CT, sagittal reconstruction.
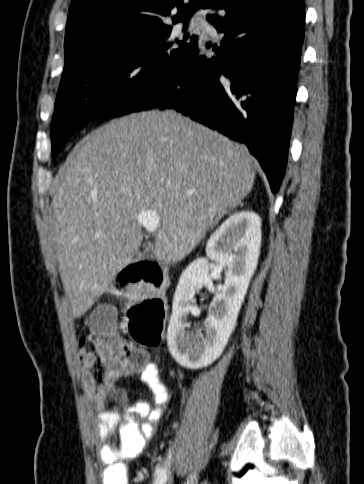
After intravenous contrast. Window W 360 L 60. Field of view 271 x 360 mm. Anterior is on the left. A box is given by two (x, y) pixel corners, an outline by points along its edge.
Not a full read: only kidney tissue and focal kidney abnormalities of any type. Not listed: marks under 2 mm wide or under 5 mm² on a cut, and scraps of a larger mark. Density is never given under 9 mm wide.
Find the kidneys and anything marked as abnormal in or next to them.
Right kidney tissue: outline (239, 210) (253, 210) (257, 214) (259, 214) (261, 222) (260, 250) (259, 257) (256, 263) (255, 272) (252, 275) (248, 288) (245, 292) (243, 302) (241, 304) (239, 314) (236, 319) (235, 326) (233, 328) (232, 333) (229, 336) (228, 342) (224, 350) (207, 367) (203, 367) (196, 371) (190, 371) (177, 363) (170, 355) (170, 352) (167, 347) (167, 329) (170, 322) (171, 313) (173, 311) (175, 291) (177, 289) (181, 274) (187, 266) (197, 258) (205, 258) (209, 261) (210, 260) (206, 253) (206, 246) (208, 244) (209, 238) (226, 218).
No focal abnormality is recorded in the right kidney on this cut.